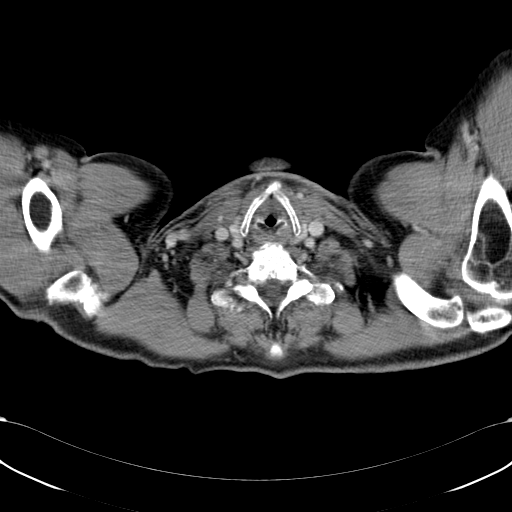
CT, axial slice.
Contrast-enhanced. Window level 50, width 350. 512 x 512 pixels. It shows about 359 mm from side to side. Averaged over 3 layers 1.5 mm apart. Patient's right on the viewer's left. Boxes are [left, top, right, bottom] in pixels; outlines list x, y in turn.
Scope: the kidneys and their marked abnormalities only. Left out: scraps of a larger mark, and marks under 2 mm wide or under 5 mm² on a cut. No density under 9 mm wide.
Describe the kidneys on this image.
No kidney is on this slice, which lies roughly 30 cm above the level of the kidneys.